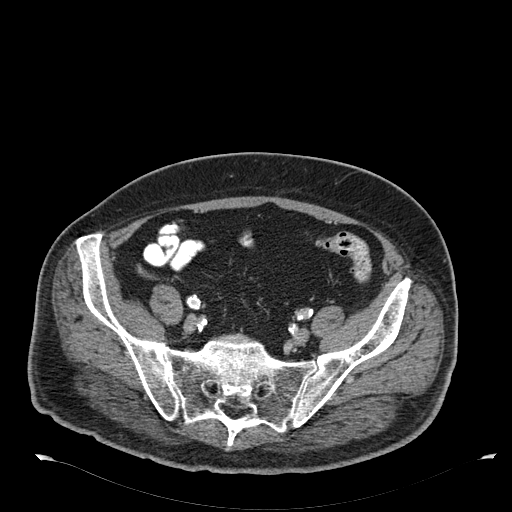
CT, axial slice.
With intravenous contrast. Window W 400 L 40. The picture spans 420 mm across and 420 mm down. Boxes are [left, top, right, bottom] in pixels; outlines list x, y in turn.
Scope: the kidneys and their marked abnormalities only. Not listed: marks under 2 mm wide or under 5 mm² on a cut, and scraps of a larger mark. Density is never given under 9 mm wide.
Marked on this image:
This slice is about 11 cm below the level of the kidneys and shows no kidney.